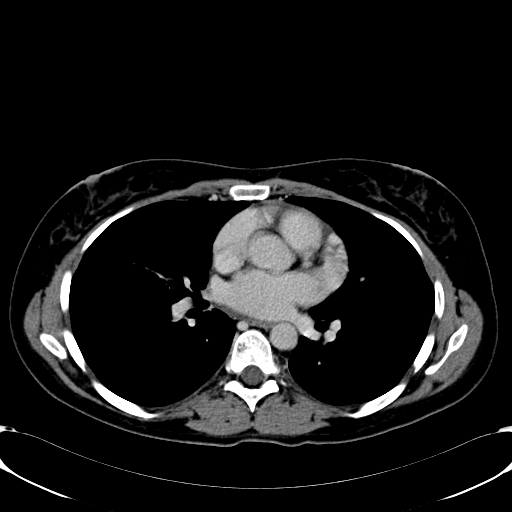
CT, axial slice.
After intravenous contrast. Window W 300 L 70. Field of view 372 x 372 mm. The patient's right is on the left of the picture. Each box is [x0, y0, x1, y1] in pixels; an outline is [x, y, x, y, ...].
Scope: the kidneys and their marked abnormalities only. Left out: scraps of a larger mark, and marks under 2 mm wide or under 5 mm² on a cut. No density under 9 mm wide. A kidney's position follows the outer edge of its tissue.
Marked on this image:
This slice is roughly 9 cm above the level of the kidneys and shows no kidney.